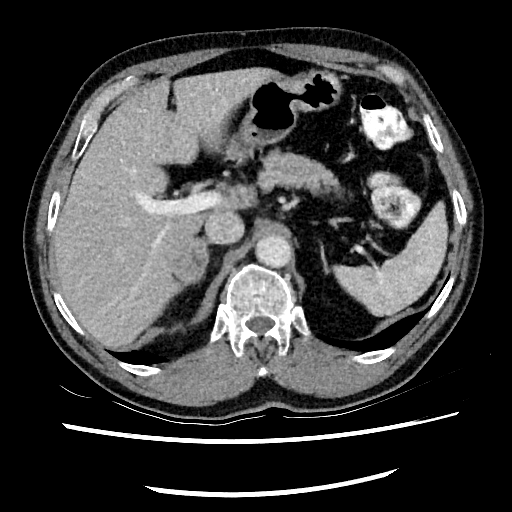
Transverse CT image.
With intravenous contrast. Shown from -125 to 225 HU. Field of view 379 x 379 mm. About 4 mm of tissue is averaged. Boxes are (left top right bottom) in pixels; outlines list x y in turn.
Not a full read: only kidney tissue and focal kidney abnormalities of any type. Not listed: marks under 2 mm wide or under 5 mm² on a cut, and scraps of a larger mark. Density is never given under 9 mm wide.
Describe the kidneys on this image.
No right kidney tissue is outlined on this cut, only the mass. The left kidney is not seen on this cut.
3.4 x 2.5 cm mass next to the right kidney, at (172 238 209 284); probably adrenal; attenuation near 70 HU.